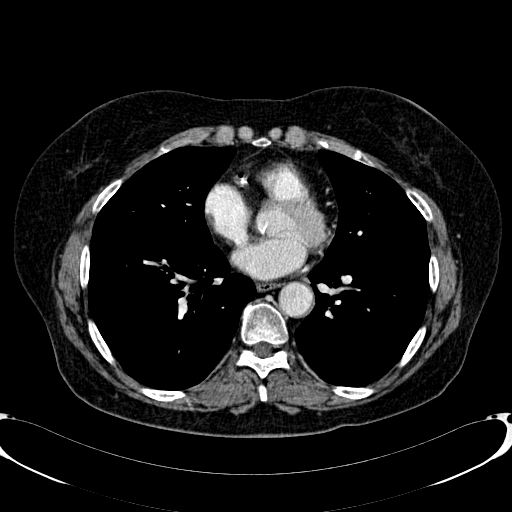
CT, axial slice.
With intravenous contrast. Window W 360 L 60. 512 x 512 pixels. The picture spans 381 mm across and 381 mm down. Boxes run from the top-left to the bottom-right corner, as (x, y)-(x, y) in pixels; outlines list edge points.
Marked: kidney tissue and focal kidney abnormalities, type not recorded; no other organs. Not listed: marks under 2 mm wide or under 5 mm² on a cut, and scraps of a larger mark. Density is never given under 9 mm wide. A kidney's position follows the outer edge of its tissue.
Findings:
The slice lies above the level of the kidney, by about 9 cm; no kidney tissue is cut.